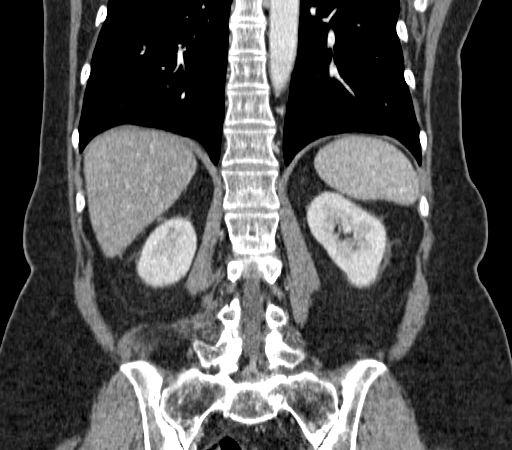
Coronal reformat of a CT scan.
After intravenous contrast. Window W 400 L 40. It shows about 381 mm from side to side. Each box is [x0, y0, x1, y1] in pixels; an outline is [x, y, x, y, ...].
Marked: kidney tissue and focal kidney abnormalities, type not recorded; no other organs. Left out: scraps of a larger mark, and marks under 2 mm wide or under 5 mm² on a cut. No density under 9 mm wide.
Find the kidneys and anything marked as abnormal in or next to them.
Right kidney tissue: [136, 214, 198, 288]. Left kidney [305, 189, 388, 288].
No lesion is recorded in the right kidney on this cut.